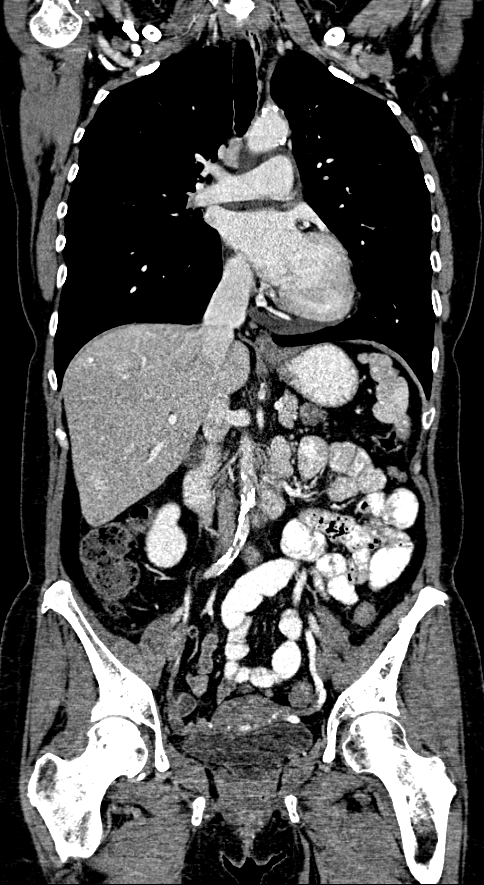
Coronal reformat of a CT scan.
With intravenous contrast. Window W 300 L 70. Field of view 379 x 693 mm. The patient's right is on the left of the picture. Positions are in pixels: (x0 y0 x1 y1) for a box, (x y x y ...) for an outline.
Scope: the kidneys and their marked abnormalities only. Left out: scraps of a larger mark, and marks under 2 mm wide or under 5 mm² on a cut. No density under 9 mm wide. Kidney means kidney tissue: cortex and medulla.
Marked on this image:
The right renal parenchyma is at (145 503 189 569). No left kidney on this image.
No focal lesion is recorded in the right kidney on this cut.